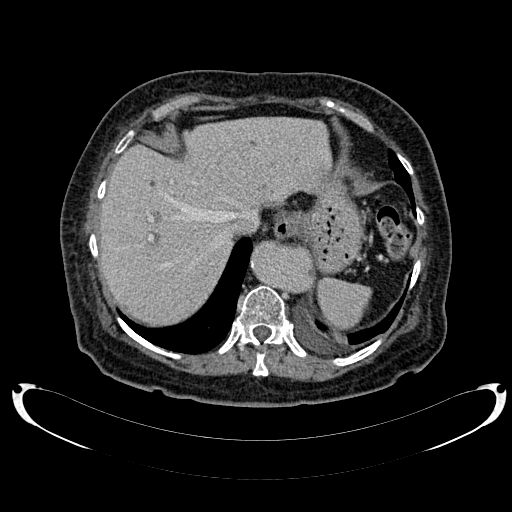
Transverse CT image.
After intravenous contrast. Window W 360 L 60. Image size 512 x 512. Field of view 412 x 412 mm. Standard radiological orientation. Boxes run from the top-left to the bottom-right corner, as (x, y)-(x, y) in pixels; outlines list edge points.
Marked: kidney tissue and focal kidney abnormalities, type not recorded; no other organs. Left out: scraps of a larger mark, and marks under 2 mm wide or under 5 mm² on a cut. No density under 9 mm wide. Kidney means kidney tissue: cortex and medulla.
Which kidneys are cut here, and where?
The slice lies above the level of the kidneys, by about 4 cm; no kidney tissue is cut.
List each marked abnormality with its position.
None.